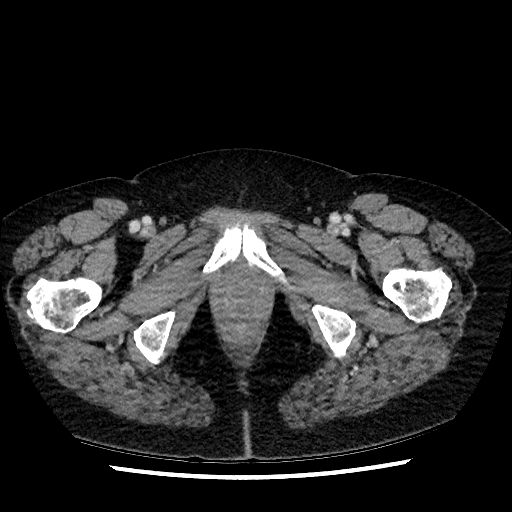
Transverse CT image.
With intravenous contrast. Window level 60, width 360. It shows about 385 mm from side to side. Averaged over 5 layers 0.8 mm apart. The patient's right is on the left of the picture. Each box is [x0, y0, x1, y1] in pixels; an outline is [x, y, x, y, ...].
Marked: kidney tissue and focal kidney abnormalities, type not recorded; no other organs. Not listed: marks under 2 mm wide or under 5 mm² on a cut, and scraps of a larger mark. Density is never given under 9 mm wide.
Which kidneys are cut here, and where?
This slice is roughly 22 cm below the level of the kidneys and shows no kidney.
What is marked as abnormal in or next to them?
None.